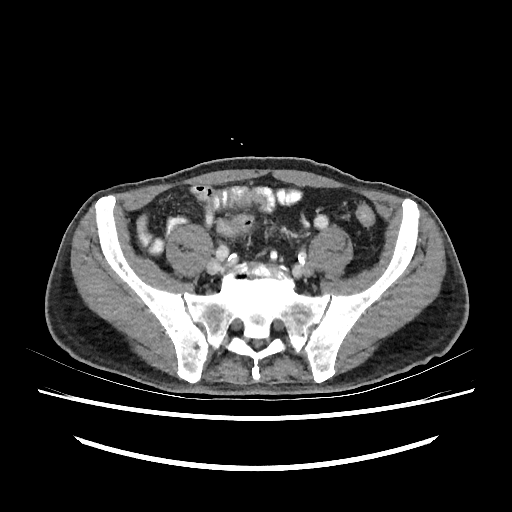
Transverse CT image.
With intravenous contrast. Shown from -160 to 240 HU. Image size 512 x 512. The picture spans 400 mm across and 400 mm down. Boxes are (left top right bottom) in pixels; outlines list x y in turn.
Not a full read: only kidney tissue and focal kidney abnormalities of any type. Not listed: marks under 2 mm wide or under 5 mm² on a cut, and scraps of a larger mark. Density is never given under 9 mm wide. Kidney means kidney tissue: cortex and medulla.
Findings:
No kidney is on this slice, which lies about 8 cm below the level of the kidneys.